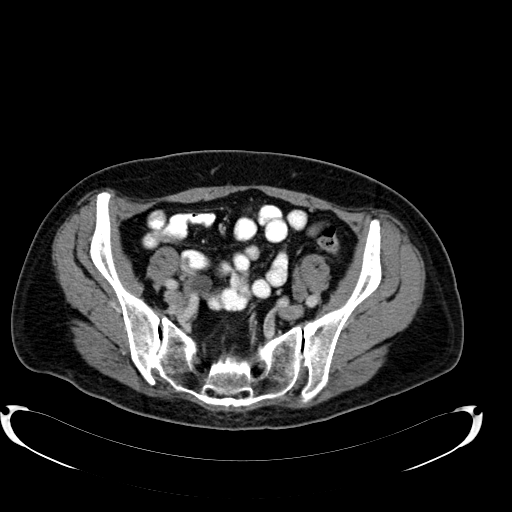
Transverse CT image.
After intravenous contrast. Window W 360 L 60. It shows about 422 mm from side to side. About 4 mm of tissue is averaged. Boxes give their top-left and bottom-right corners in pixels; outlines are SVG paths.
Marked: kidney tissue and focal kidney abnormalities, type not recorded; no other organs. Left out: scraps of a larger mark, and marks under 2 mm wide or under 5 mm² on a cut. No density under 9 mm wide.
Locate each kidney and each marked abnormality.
No kidney is on this slice, which lies roughly 10 cm below the level of the kidneys.